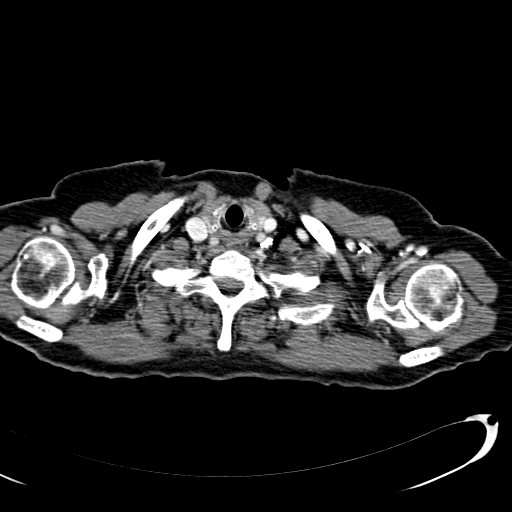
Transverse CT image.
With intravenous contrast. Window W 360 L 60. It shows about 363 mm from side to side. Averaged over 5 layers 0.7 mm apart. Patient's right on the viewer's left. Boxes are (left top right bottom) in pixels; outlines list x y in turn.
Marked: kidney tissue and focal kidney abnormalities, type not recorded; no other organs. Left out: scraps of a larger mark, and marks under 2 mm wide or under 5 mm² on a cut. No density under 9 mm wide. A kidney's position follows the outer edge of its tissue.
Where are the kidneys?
This slice is roughly 26 cm above the level of the kidneys and shows no kidney.
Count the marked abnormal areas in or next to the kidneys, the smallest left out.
None.